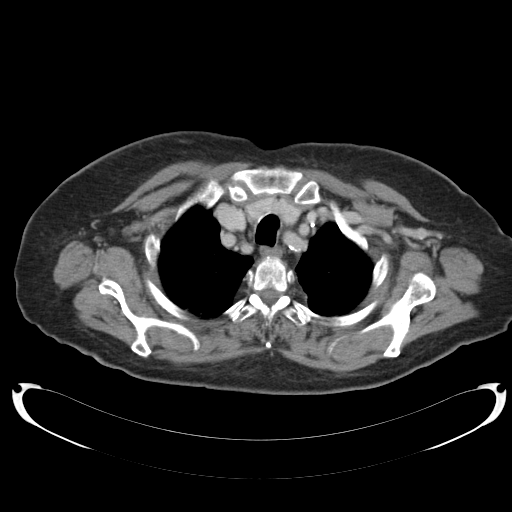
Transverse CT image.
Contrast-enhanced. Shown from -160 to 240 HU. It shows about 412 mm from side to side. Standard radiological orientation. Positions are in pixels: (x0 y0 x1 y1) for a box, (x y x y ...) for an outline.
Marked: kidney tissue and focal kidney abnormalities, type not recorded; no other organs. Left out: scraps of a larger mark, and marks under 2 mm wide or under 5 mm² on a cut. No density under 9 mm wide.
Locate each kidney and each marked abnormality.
The slice lies above the level of the kidneys, by roughly 22 cm; no kidney tissue is cut.